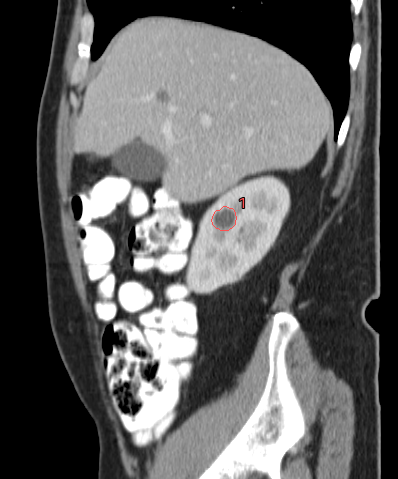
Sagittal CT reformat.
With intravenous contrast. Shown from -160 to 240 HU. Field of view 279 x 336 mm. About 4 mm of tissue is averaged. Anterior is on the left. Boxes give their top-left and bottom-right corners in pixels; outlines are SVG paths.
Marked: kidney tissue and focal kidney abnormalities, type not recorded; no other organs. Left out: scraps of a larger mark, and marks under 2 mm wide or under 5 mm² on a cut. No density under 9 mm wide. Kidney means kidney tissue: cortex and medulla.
Right kidney tissue: outline M260 177L276 178L283 183L289 191L290 206L284 218L283 224L280 228L279 235L270 248V250L260 260L259 263L252 267L240 280L231 285H224L219 289H216L213 293H195L190 289L188 285L187 272L191 260L194 242L199 232L204 214L213 203L227 191L231 190L235 186L241 185L244 182Z.
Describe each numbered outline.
1. 1.6 x 1.5 cm lesion of the right kidney, anterior middle third, about 15 HU inside, near water density.